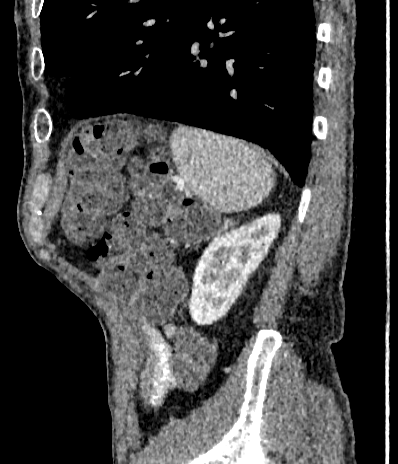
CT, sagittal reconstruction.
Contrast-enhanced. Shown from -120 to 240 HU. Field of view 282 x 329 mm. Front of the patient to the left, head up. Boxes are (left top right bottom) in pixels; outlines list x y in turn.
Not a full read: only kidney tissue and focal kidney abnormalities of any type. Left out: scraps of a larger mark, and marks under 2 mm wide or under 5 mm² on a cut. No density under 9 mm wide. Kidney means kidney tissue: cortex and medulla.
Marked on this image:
Left kidney (188 211 283 326).
No lesion is recorded in the left kidney on this cut.